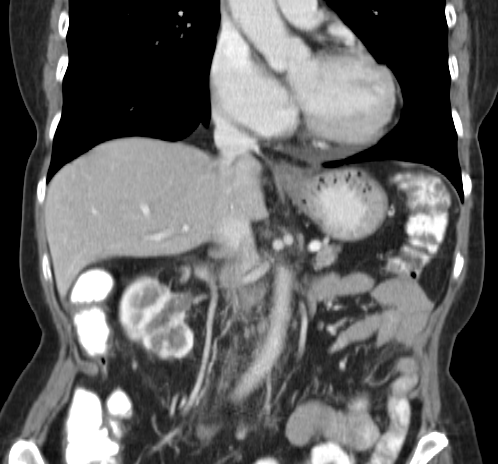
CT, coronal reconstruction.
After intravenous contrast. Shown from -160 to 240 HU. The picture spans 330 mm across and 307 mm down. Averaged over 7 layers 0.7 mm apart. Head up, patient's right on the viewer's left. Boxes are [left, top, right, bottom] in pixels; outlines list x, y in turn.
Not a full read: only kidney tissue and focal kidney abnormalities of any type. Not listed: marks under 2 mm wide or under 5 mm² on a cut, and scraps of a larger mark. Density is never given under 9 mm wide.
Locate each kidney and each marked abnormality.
Right kidney tissue: [118, 277, 196, 360]. No left kidney on this image.
No focal lesion is recorded in the right kidney on this cut.